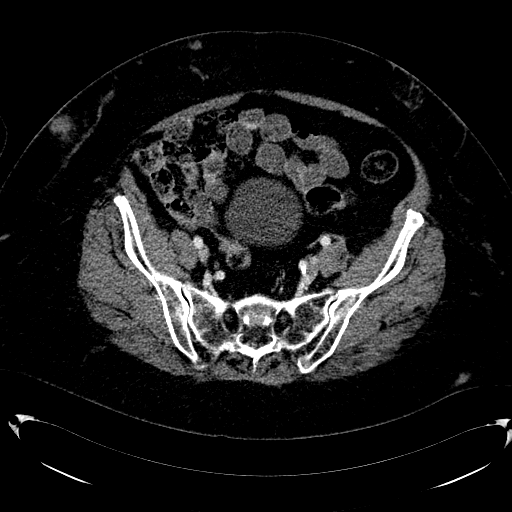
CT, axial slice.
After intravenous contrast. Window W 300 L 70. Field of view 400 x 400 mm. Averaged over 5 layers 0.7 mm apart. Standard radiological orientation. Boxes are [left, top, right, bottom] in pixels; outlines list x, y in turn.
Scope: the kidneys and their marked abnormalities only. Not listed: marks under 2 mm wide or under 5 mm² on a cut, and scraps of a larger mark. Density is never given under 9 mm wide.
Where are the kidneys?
This slice is about 6 cm below the level of the kidneys and shows no kidney.
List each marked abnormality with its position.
None.